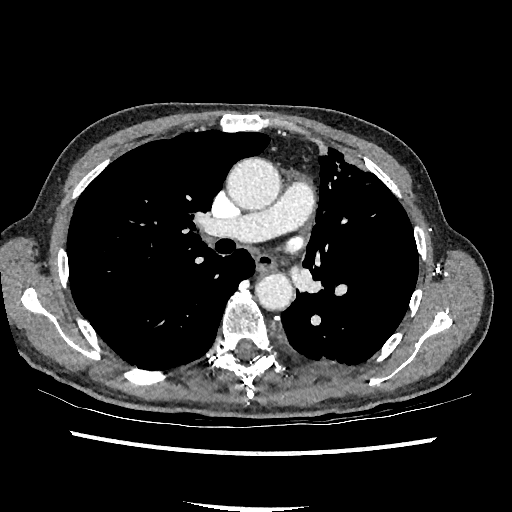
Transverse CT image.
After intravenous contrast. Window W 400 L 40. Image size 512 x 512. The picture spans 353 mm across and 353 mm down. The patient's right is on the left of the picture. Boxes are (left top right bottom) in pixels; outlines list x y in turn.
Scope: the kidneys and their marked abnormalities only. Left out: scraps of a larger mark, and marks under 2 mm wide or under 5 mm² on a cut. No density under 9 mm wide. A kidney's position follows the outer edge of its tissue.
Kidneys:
This slice is about 14 cm above the level of the kidneys and shows no kidney.